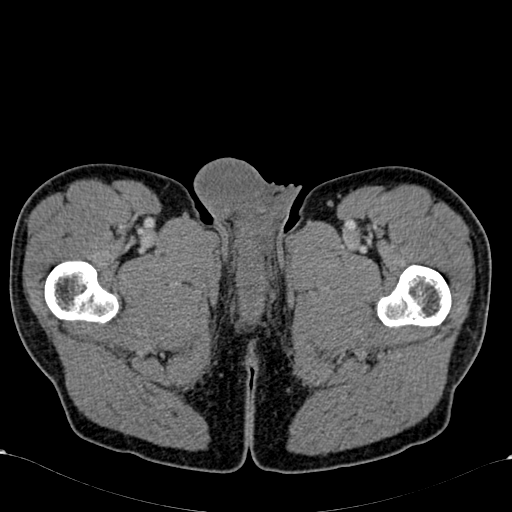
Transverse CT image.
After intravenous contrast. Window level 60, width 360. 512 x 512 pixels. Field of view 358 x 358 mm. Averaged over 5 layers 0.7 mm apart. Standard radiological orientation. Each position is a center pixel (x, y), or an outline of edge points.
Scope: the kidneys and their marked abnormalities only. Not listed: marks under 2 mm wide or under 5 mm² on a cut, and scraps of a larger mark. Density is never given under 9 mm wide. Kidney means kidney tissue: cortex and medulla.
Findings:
This slice is roughly 25 cm below the level of the kidney and shows no kidney.